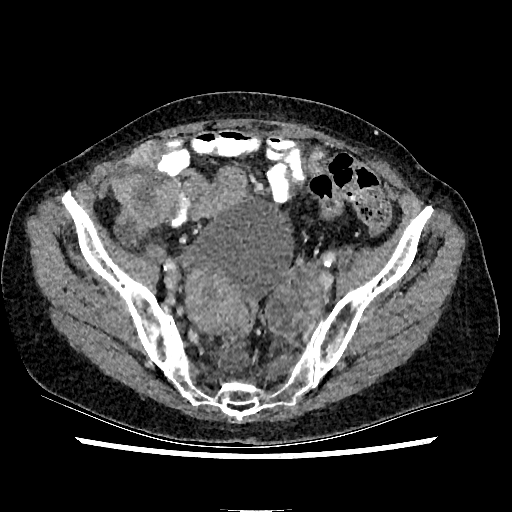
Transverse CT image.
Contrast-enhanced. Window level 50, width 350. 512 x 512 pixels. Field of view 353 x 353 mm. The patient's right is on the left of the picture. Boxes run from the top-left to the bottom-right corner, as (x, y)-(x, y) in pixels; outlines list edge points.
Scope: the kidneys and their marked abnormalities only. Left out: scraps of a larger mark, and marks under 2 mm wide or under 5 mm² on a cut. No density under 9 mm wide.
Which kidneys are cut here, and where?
The slice lies below the level of the kidneys, by about 9 cm; no kidney tissue is cut.
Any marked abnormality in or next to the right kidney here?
No.
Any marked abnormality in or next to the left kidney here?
No.